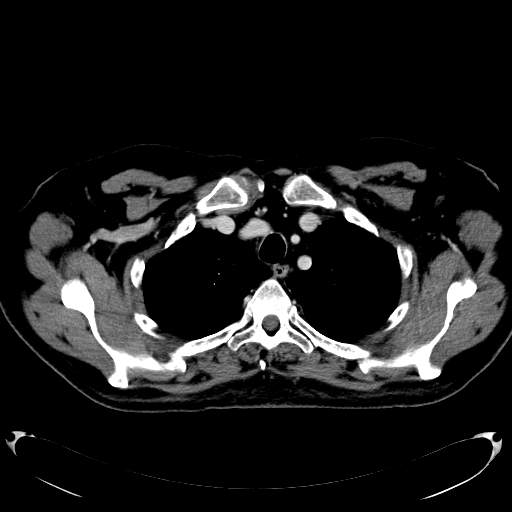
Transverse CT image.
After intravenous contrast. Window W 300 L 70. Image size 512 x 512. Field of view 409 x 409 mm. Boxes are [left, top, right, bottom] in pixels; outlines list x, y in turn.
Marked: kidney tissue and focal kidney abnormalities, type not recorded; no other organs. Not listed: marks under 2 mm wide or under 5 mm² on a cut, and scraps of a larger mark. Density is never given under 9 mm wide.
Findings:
No kidney is on this slice, which lies roughly 21 cm above the level of the kidneys.